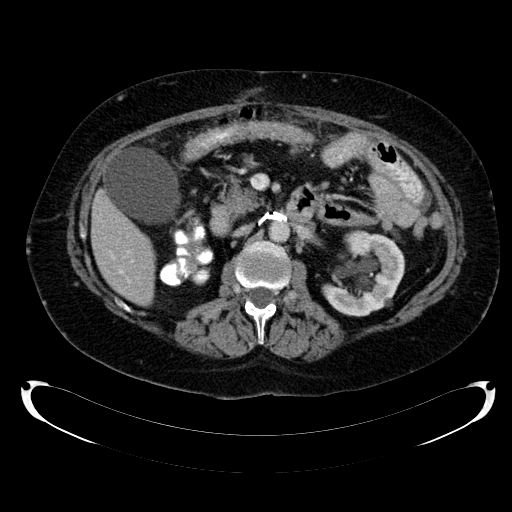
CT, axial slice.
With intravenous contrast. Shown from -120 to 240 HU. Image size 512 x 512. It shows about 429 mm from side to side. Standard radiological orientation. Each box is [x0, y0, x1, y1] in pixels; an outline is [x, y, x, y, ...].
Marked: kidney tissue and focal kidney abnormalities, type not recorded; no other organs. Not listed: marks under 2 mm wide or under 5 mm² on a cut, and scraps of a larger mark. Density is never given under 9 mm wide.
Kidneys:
There is no right kidney. Left kidney tissue: outline [356, 232, 368, 233, 371, 235, 383, 235, 386, 238, 393, 240, 402, 252, 403, 257, 405, 258, 405, 272, 403, 273, 403, 277, 400, 284, 397, 286, 393, 298, 386, 298, 384, 300, 383, 308, 372, 311, 369, 315, 364, 316, 354, 316, 340, 313, 338, 310, 333, 308, 332, 305, 327, 301, 322, 291, 322, 286, 328, 284, 335, 286, 336, 288, 346, 289, 355, 297, 359, 298, 362, 297, 365, 292, 371, 291, 374, 288, 376, 283, 375, 277, 376, 274, 382, 270, 382, 264, 380, 259, 374, 252, 364, 251, 348, 245, 345, 241, 346, 236, 348, 234], at the level of its mid portion.
Area marked in the left renal sinus, outline [359, 259, 364, 261, 368, 259, 372, 259, 375, 262, 375, 267, 366, 276, 368, 280, 368, 285, 363, 287, 360, 287, 358, 285, 354, 273, 352, 273, 351, 277, 348, 276, 345, 278, 342, 278, 337, 273, 338, 268, 340, 266, 347, 263, 355, 263]; lesion or part of the collecting system, not told apart; average density 0 HU, darker than the nearby kidney tissue (about 80 HU).
Abnormality of the left kidney, posterolateral part, 9 by 9 mm, at [383, 297, 394, 308].